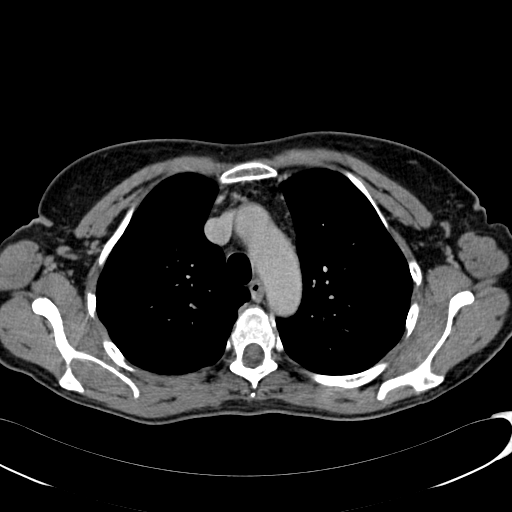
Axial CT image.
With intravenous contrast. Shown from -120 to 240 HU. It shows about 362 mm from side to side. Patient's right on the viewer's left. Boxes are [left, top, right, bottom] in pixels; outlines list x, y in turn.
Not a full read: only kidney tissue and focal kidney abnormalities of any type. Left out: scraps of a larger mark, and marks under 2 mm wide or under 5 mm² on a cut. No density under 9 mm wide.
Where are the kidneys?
The slice lies above the level of the kidneys, by roughly 16 cm; no kidney tissue is cut.
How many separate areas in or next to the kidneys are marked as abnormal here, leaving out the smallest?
None.